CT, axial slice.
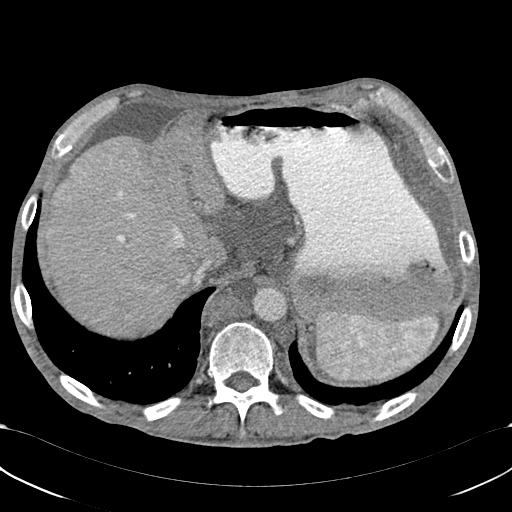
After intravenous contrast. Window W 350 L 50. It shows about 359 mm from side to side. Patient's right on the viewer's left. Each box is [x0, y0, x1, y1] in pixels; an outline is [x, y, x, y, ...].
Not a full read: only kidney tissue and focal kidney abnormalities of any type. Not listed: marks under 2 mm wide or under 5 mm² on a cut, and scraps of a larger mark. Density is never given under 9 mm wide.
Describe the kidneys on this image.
The slice lies above the level of the kidney, by roughly 5 cm; no kidney tissue is cut.